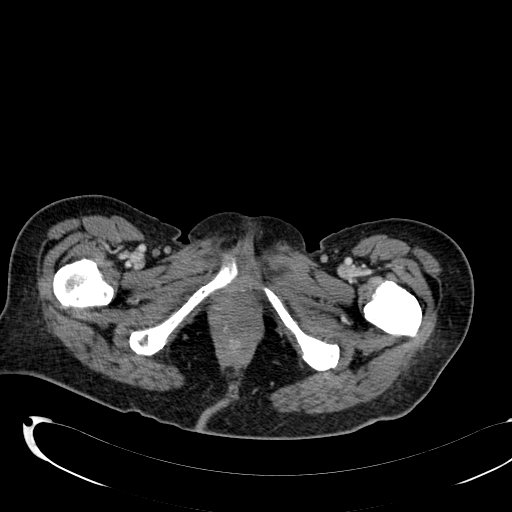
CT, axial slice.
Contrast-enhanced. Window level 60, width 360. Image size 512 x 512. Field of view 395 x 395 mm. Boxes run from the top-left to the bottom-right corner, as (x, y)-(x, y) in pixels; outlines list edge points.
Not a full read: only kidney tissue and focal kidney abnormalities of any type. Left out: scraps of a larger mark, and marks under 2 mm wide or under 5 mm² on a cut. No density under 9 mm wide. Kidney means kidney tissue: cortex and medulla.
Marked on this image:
The slice lies below the level of the kidneys, by roughly 19 cm; no kidney tissue is cut.